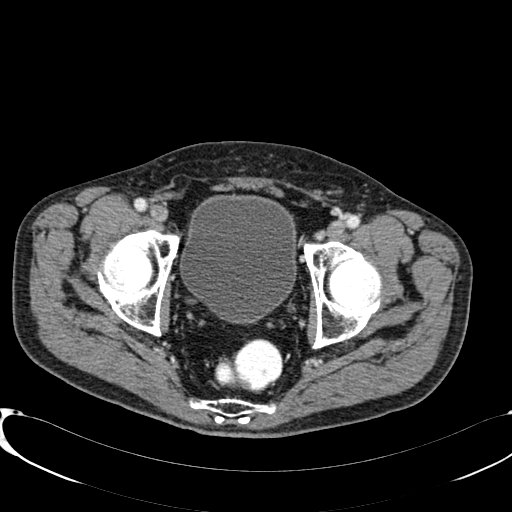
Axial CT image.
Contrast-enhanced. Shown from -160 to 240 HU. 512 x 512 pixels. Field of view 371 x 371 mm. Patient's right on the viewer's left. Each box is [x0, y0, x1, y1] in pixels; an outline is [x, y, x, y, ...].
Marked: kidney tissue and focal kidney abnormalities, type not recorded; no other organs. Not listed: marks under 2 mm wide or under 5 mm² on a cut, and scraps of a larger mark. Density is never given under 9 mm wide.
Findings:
No kidney is on this slice, which lies about 17 cm below the level of the kidneys.